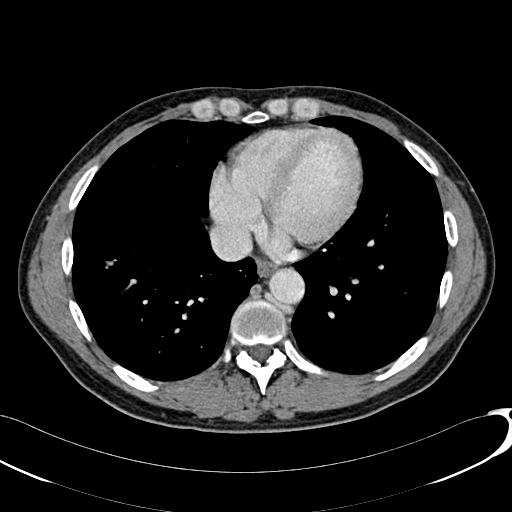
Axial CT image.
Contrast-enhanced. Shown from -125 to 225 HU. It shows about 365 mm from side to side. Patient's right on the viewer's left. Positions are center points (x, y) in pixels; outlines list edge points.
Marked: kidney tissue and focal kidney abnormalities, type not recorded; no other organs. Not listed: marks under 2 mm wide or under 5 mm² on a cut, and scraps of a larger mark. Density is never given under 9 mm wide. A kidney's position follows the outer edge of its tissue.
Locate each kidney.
No kidney is on this slice, which lies roughly 8 cm above the level of the kidneys.
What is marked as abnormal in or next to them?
None.